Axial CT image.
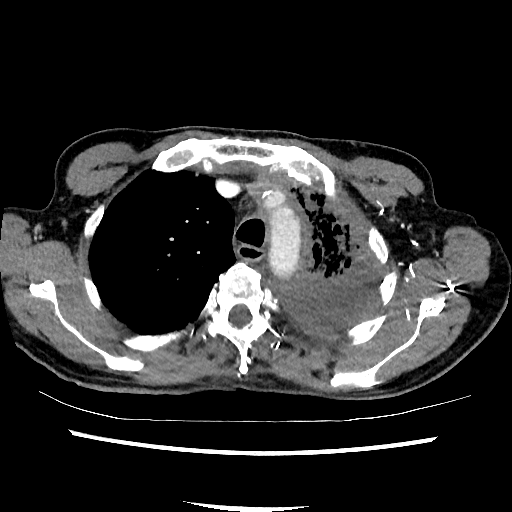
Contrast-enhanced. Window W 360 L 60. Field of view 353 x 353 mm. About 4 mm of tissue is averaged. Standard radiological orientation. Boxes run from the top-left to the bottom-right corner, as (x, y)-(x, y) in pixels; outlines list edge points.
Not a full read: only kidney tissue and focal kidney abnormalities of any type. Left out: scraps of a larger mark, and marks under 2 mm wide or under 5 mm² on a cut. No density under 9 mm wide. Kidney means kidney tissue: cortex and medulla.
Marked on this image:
No kidney is on this slice, which lies about 19 cm above the level of the kidneys.